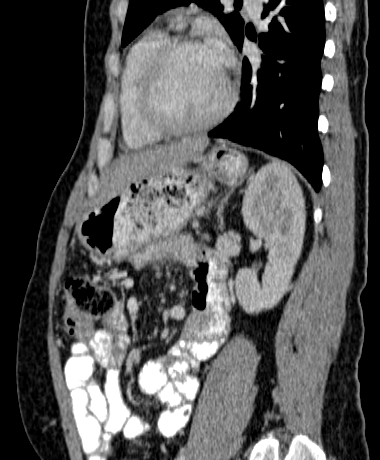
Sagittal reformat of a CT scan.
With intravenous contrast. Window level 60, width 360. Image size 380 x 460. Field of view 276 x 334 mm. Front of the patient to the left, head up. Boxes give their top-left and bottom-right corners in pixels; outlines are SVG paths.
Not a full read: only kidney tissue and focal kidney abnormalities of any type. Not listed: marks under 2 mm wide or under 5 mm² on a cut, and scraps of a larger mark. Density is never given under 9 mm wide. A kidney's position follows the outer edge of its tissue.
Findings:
Left kidney x1=233 y1=159 x2=308 y2=316.
The left kidney shows no marked focal lesion here.